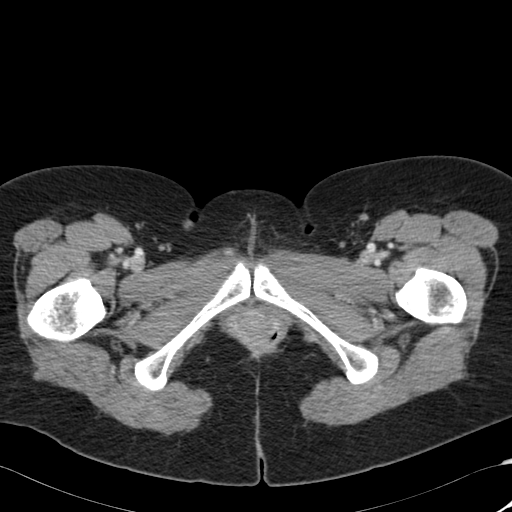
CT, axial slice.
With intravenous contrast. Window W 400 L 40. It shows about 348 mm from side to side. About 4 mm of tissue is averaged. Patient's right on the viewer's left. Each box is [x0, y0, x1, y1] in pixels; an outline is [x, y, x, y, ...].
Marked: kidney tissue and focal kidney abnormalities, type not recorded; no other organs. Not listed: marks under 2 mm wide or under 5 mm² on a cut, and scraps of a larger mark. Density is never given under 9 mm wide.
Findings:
The slice lies below the level of the kidneys, by roughly 18 cm; no kidney tissue is cut.